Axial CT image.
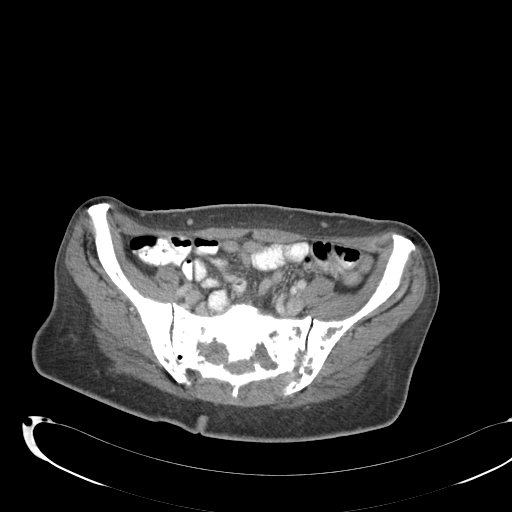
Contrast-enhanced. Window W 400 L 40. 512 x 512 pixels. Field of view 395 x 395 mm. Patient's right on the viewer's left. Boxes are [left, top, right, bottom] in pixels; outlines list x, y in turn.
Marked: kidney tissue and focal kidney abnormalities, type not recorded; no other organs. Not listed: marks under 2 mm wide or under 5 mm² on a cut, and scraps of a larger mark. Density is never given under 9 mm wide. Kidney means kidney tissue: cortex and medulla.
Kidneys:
The slice lies below the level of the kidneys, by about 5 cm; no kidney tissue is cut.